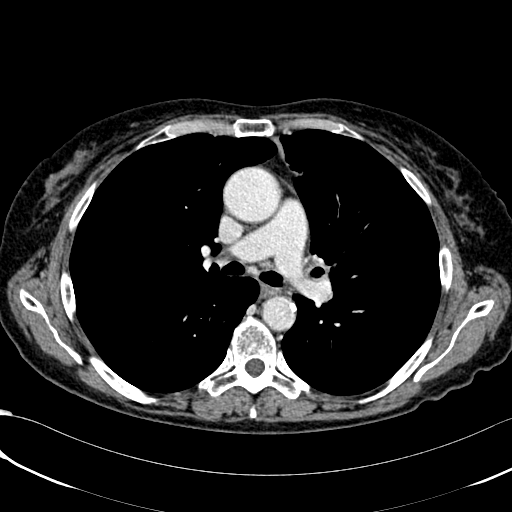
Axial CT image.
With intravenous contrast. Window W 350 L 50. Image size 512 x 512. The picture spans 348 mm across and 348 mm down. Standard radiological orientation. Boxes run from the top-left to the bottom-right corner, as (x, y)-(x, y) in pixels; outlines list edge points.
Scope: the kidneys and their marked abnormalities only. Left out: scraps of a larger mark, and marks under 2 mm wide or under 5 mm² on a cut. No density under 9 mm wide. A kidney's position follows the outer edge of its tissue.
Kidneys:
No kidney is on this slice, which lies roughly 16 cm above the level of the kidneys.